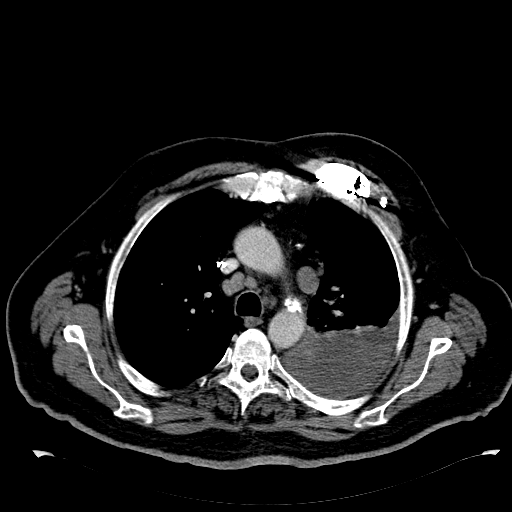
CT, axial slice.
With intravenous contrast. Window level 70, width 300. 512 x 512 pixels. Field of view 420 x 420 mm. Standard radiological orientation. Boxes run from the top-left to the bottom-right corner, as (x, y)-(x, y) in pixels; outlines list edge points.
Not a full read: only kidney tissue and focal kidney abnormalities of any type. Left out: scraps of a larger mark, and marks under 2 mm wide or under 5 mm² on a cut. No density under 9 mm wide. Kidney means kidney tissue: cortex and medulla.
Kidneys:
The slice lies above the level of the kidneys, by roughly 20 cm; no kidney tissue is cut.